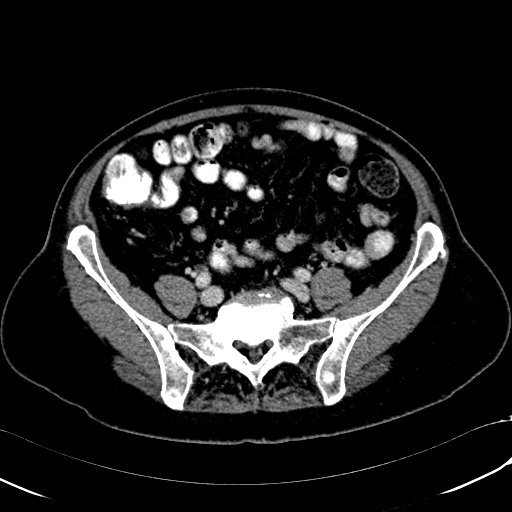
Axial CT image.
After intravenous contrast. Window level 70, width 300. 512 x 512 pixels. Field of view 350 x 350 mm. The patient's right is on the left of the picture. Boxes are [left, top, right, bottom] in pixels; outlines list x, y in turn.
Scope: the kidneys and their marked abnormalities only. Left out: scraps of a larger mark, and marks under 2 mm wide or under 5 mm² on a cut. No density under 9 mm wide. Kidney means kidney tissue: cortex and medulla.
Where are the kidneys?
This slice is roughly 5 cm below the level of the kidneys and shows no kidney.
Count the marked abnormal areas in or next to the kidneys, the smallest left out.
None.